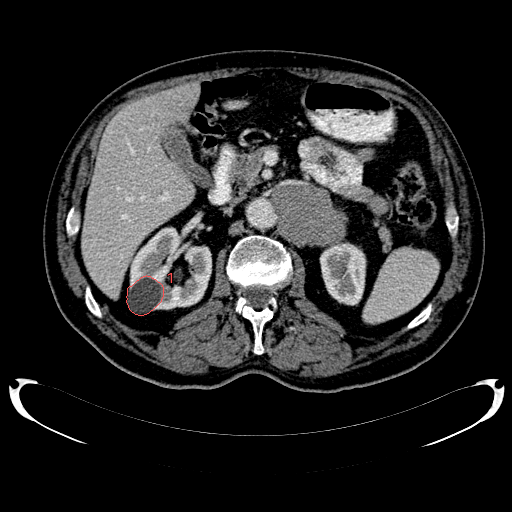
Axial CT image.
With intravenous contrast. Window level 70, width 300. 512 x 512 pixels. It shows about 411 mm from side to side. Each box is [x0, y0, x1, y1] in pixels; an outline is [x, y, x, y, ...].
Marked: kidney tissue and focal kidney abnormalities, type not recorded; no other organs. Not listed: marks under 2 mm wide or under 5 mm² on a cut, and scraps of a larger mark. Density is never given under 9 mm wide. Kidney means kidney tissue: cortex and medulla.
Right kidney tissue: outline [163, 228, 172, 229, 179, 241, 176, 251, 163, 263, 164, 264, 168, 262, 171, 265, 170, 273, 166, 278, 166, 281, 168, 284, 181, 285, 187, 278, 189, 269, 184, 259, 189, 246, 205, 246, 209, 249, 211, 254, 211, 272, 204, 295, 198, 302, 186, 307, 176, 309, 153, 310, 160, 301, 162, 296, 161, 286, 155, 281, 146, 277, 142, 279, 132, 288, 129, 288, 129, 281, 131, 276, 131, 266, 136, 255, 145, 243, 159, 230]. Left kidney tissue: outline [344, 243, 358, 246, 361, 249, 367, 262, 365, 286, 362, 298, 360, 302, 354, 306, 341, 304, 333, 299, 324, 283, 320, 264, 321, 255, 327, 249]; the slice crosses its upper third.
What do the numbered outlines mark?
1. The right kidney has a focal lesion of 31 x 24 mm, posterolateral part, attenuation near 10 HU, near water density.